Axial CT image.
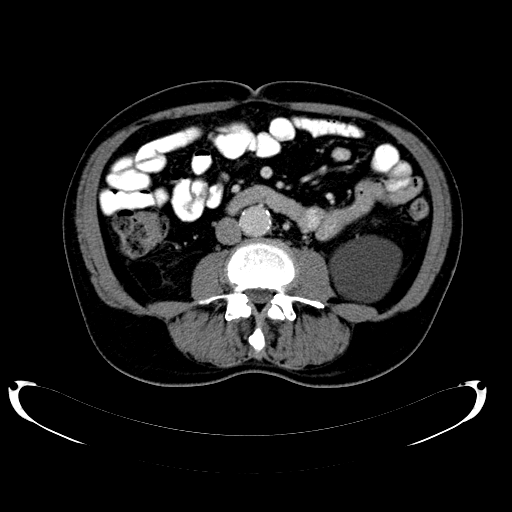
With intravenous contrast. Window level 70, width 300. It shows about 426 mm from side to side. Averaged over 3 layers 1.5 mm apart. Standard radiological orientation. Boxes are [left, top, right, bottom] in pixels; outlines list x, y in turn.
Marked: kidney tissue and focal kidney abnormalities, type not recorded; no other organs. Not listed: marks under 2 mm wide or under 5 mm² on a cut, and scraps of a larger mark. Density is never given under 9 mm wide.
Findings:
No right kidney on this image. On the left, this cut meets only the abnormality; it joins the kidney tissue on other slices.
63 by 57 mm abnormality of the left kidney, outline [359, 235, 376, 235, 387, 240, 390, 240, 399, 246, 403, 253, 402, 265, 391, 290, 381, 300, 375, 303, 357, 303, 343, 298, 335, 288, 335, 285, 330, 277, 329, 261, 332, 253, 338, 248, 340, 244, 349, 239, 353, 239]; about 5 HU inside, near water density.